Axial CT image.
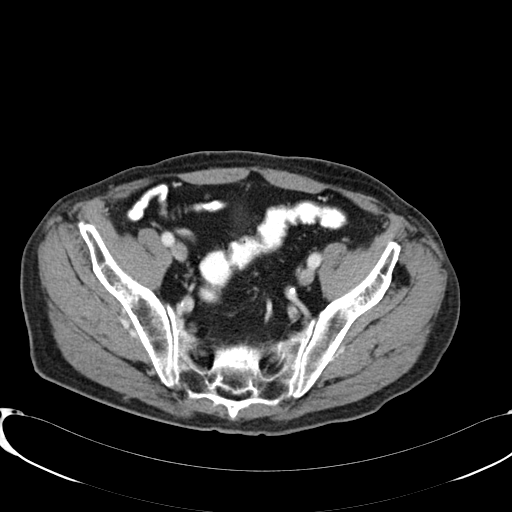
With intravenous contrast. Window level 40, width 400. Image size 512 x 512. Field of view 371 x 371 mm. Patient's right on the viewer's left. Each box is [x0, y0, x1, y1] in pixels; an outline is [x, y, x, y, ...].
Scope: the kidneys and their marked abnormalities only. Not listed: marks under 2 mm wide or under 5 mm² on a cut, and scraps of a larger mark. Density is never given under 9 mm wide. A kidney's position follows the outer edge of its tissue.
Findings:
No kidney is on this slice, which lies about 12 cm below the level of the kidneys.